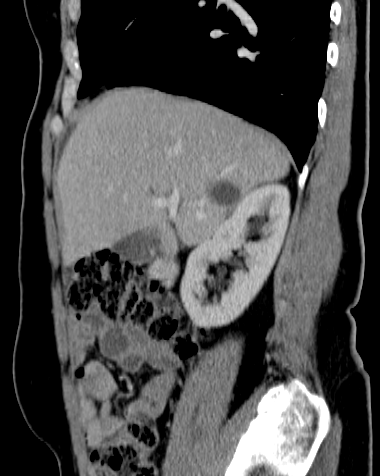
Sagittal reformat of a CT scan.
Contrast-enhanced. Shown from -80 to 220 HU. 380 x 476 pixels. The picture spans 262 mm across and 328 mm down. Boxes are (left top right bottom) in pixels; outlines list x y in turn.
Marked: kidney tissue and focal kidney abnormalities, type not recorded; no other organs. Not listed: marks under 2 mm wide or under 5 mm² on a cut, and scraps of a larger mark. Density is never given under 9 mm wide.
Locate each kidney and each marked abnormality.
Right kidney tissue: outline (268 185 283 185 288 190 290 198 288 226 276 260 255 297 247 304 244 311 237 318 223 326 217 326 209 329 203 328 196 324 188 315 188 311 185 308 181 299 181 283 185 274 188 259 192 251 202 242 211 241 213 239 219 227 233 214 238 204 246 196 254 190).
No focal abnormality is marked in the right kidney on this image.